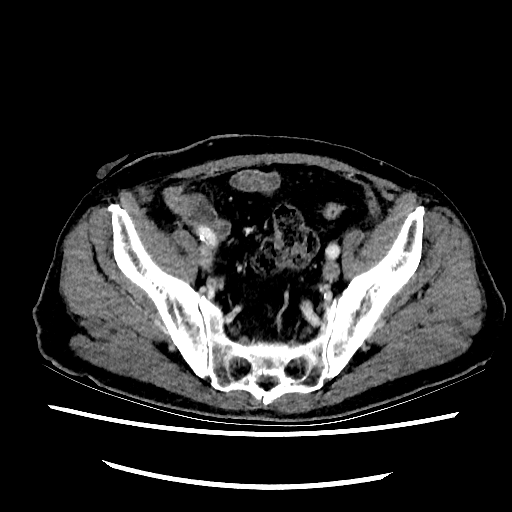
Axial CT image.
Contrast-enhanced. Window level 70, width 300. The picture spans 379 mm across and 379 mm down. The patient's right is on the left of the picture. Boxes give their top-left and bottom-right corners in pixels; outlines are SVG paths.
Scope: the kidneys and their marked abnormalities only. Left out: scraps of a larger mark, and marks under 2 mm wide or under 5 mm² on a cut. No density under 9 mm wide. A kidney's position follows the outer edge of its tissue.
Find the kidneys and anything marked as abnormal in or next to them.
No kidney is on this slice, which lies about 12 cm below the level of the kidneys.